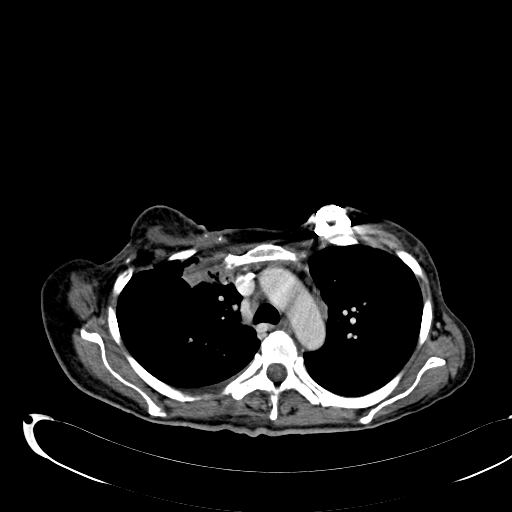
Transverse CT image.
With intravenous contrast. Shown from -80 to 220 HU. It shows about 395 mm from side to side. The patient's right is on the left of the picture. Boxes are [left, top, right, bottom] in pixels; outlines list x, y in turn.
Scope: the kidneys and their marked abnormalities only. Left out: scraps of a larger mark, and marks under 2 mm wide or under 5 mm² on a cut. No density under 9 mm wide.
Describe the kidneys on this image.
This slice is about 15 cm above the level of the kidneys and shows no kidney.